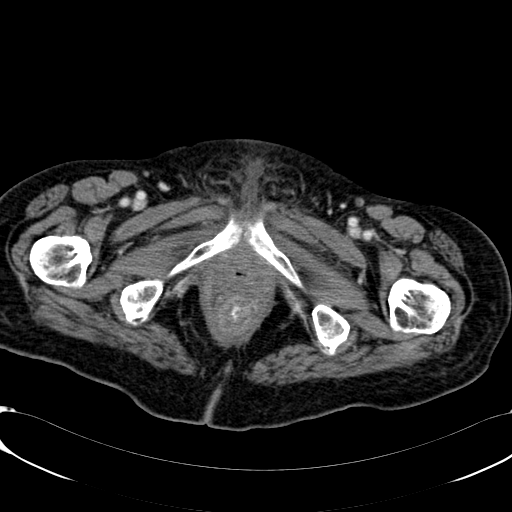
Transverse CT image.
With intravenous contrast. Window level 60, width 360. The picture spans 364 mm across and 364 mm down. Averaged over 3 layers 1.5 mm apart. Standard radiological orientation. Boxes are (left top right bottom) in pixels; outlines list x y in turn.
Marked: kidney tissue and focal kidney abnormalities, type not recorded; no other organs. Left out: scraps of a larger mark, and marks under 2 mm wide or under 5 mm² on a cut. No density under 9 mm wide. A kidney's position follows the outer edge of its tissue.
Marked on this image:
No kidney is on this slice, which lies roughly 19 cm below the level of the kidneys.